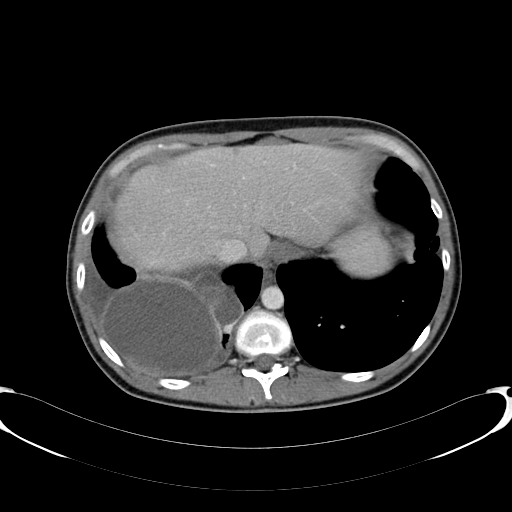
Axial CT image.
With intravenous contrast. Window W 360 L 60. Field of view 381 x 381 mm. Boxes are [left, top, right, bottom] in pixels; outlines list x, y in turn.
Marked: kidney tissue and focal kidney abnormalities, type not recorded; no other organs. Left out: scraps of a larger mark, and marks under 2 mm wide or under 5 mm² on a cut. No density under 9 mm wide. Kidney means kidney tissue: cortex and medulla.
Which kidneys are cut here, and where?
No kidney is on this slice, which lies less than 3 cm above the level of the kidneys.
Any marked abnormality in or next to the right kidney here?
No.
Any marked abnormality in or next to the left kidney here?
No.